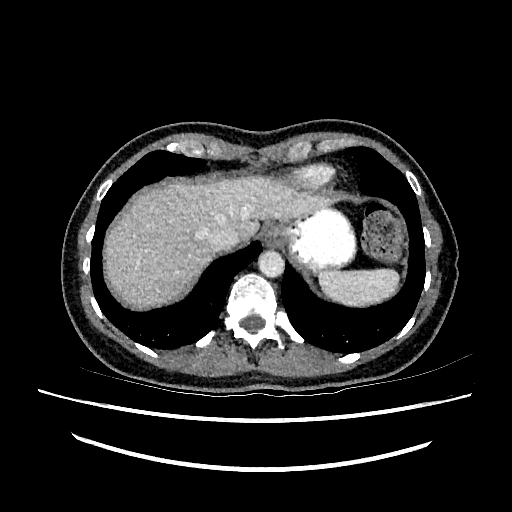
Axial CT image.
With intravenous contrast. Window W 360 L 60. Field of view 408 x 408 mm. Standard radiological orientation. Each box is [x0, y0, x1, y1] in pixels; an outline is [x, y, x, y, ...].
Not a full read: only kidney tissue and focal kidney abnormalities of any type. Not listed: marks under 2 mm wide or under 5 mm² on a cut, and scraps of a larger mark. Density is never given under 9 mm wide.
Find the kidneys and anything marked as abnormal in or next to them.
No kidney is on this slice, which lies less than 3 cm above the level of the kidneys.